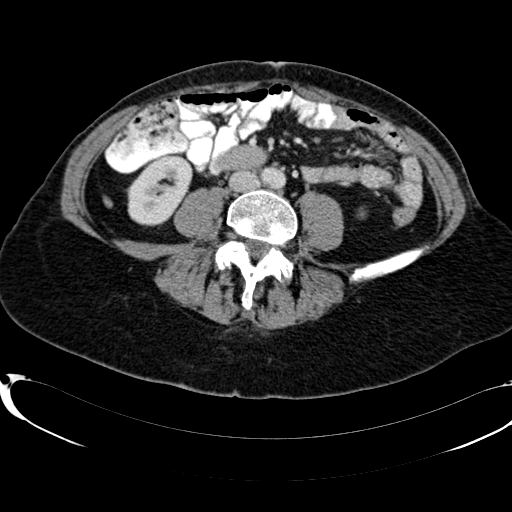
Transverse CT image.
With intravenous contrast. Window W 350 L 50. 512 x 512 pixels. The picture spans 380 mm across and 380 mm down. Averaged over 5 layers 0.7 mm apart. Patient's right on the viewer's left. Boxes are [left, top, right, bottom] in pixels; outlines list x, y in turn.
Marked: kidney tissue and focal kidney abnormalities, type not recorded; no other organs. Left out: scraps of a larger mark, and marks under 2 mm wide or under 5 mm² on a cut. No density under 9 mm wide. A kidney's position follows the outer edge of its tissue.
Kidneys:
The right renal parenchyma is at [126, 154, 193, 228], at the level of its lower third. Left kidney tissue: [355, 205, 368, 220].
No focal abnormality is marked in either kidney on this image.